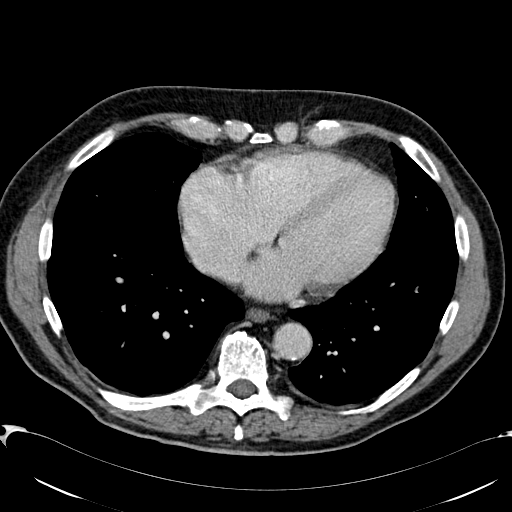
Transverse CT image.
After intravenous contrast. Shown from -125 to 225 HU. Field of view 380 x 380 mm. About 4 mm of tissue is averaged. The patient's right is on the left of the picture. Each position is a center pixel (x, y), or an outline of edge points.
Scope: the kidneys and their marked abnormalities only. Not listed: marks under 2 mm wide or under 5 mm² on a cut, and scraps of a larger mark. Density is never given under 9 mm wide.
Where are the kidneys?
This slice is roughly 9 cm above the level of the kidney and shows no kidney.
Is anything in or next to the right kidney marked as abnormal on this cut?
No.
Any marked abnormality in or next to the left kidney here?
No.